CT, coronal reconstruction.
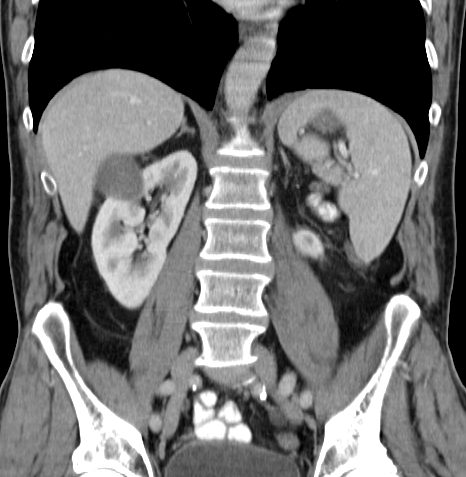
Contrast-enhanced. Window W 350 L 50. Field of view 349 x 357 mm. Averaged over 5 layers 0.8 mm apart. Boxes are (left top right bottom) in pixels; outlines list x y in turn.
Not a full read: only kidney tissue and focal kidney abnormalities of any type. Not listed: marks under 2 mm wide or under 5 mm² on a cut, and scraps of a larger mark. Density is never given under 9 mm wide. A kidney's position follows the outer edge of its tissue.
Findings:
Right kidney tissue: outline (180 149 186 149 197 163 197 177 194 183 194 188 187 202 185 212 183 214 177 231 167 246 166 257 162 269 151 292 138 308 130 309 121 305 110 292 110 290 107 288 106 283 99 273 94 253 92 250 92 231 94 228 95 220 99 210 106 202 101 195 119 195 122 198 132 200 135 202 140 201 140 203 143 206 143 229 142 232 140 232 137 235 139 244 138 248 135 250 133 255 133 259 137 260 141 257 147 247 147 236 150 231 152 217 154 213 159 209 163 199 168 196 165 194 165 190 162 187 157 186 150 192 150 196 141 200 143 195 141 171 149 165 154 164 157 161). Left kidney (291 226 325 259).
| Finding | Site and notes | Size | Density | Location |
|---|---|---|---|---|
| lesion, right kidney | lateral upper third | 41 x 38 mm | mean about 40 HU, darker than the nearby kidney tissue (about 130 HU) | outline (113 153 132 153 135 162 139 166 141 170 143 183 143 197 138 202 123 199 118 195 104 196 98 189 92 188 98 166 101 162) |
No lesion is recorded in the left kidney on this cut.